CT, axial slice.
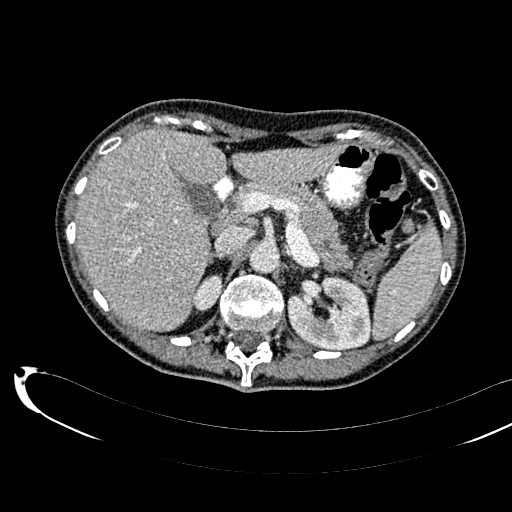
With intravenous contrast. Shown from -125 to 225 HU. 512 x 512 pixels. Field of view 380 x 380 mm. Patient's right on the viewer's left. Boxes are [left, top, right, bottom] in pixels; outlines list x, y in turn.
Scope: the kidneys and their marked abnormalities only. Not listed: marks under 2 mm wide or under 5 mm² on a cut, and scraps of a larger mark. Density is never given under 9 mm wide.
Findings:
Right kidney tissue: outline [210, 276, 217, 276, 218, 278, 221, 279, 221, 290, 219, 296, 218, 295, 217, 296, 216, 302, 209, 309, 205, 310, 195, 309, 193, 306, 193, 298, 195, 292, 197, 291, 198, 287, 201, 285, 203, 280, 209, 278], cut through its upper pole. Left kidney tissue: outline [326, 278, 338, 278, 346, 280, 347, 282, 354, 284, 364, 292, 366, 302, 368, 303, 369, 317, 371, 318, 371, 338, 366, 344, 356, 348, 343, 350, 323, 349, 303, 340, 301, 337, 299, 337, 299, 335, 292, 327, 288, 313, 288, 300, 291, 296, 298, 295, 304, 302, 310, 305, 310, 307, 314, 311, 315, 316, 323, 319, 324, 321, 326, 321, 333, 315, 339, 314, 341, 312, 340, 307, 329, 296, 327, 296, 325, 294, 325, 291, 323, 290, 322, 283, 323, 280]; the slice crosses its interpolar region.
No focal lesion is recorded in either kidney on this cut.